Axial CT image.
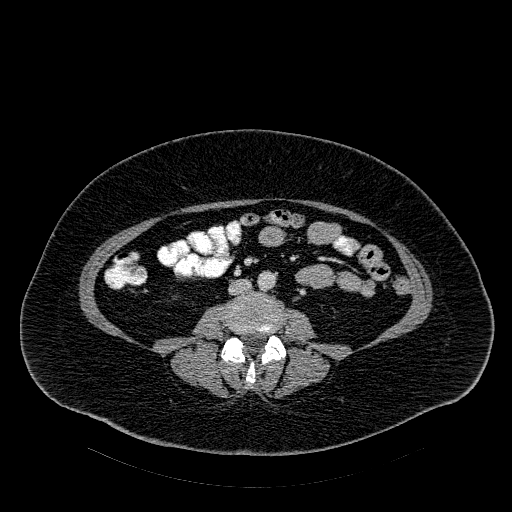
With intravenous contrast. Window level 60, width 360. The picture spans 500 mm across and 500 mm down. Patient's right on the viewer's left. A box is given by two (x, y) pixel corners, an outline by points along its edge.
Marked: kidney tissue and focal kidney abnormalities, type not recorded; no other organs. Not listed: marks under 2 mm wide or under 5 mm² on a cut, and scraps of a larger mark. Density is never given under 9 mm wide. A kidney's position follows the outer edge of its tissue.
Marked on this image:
No kidney is on this slice, which lies less than 3 cm below the level of the kidneys.